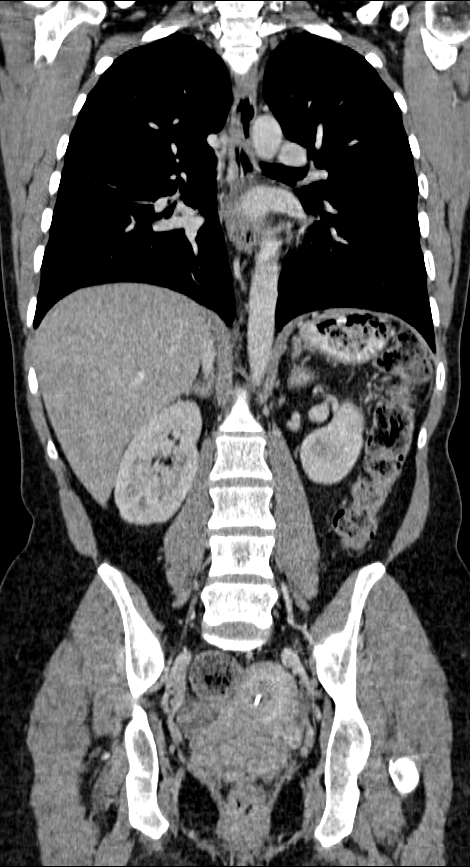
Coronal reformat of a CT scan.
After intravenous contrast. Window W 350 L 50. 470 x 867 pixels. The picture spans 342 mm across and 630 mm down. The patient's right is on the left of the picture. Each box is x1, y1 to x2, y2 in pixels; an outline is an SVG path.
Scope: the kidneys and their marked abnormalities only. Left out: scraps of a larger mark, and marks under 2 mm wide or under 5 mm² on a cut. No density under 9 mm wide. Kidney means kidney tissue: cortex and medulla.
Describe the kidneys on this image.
Right kidney x1=112 y1=399 x2=204 y2=528. Left kidney tissue: in two parts, outline M296 370H308L312 375V378L304 384H292L291 383V376Z and outline M342 403H352L356 407L362 410L358 411L357 413L360 416L362 422L364 423L363 426L365 428L362 433L363 446L358 454L355 464L342 481L334 485H321L319 483H315L312 481L304 471L301 456V444L308 434L317 427H325L328 425L333 418L335 412L334 409L339 407Z.
No focal lesion is recorded in either kidney on this cut.